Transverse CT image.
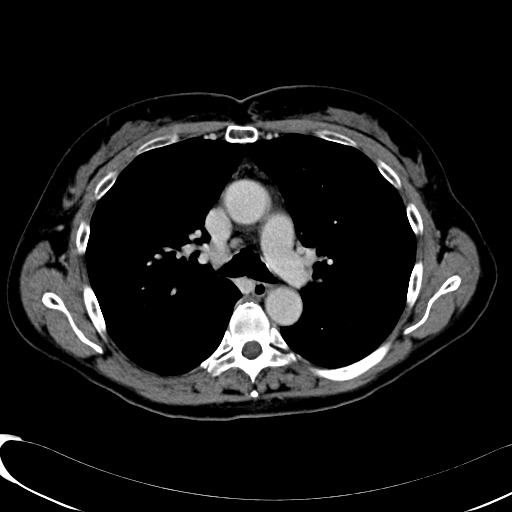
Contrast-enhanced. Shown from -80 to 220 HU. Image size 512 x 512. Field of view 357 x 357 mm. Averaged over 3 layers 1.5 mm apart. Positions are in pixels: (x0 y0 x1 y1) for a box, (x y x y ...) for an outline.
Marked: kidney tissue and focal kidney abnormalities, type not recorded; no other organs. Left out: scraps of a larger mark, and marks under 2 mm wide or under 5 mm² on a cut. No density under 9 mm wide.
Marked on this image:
The slice lies above the level of the kidneys, by roughly 17 cm; no kidney tissue is cut.